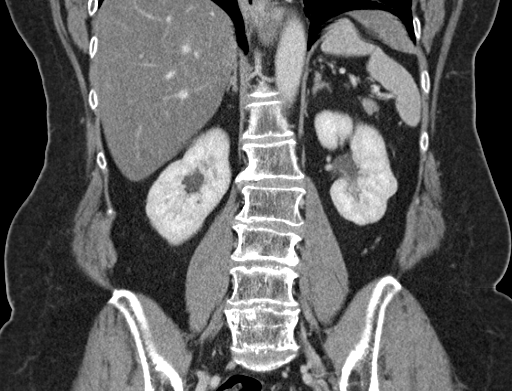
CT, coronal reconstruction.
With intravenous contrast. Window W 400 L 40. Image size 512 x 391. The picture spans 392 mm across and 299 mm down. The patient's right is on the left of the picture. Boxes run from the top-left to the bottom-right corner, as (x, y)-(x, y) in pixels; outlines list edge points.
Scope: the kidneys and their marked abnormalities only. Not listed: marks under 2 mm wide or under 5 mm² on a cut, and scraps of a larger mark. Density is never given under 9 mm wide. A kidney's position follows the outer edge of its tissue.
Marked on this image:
Right kidney (144, 126)-(233, 245). Left kidney (312, 110)-(400, 227).
No focal abnormality is marked in either kidney on this image.